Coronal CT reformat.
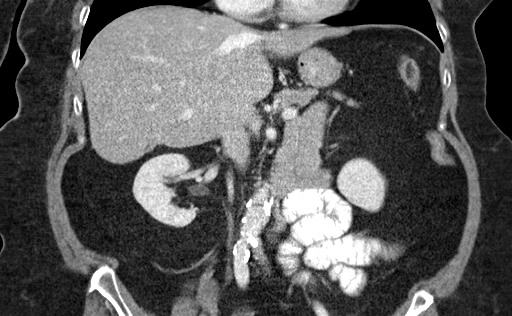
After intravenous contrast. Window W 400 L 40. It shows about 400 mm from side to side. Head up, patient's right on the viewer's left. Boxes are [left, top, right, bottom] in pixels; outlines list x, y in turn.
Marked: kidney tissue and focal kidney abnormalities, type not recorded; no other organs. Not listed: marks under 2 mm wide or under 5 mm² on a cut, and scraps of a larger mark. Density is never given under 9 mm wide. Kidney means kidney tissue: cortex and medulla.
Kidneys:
The right renal parenchyma is at [131, 151, 197, 229]. Left kidney [335, 156, 387, 214].
No focal lesion is recorded in the right kidney on this cut.